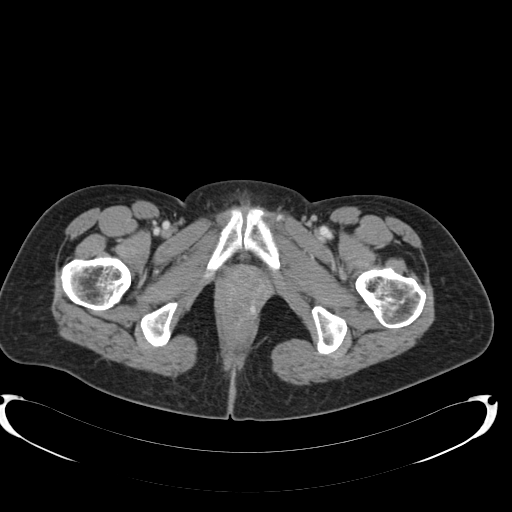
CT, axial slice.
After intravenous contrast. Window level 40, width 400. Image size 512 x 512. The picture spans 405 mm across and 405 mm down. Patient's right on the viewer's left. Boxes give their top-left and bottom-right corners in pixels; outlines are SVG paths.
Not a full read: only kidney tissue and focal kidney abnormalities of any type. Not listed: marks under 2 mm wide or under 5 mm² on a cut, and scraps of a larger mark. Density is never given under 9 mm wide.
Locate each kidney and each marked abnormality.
No kidney is on this slice, which lies roughly 21 cm below the level of the kidney.